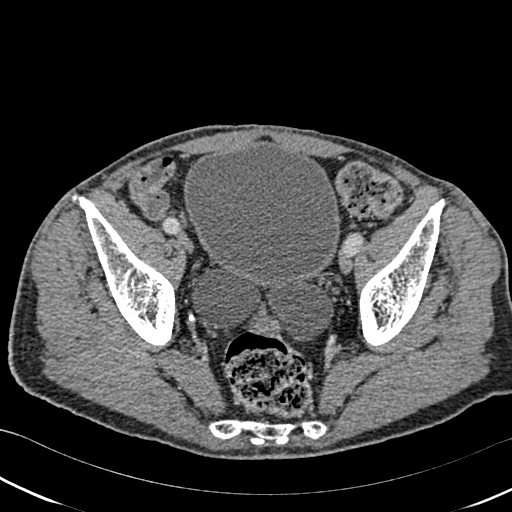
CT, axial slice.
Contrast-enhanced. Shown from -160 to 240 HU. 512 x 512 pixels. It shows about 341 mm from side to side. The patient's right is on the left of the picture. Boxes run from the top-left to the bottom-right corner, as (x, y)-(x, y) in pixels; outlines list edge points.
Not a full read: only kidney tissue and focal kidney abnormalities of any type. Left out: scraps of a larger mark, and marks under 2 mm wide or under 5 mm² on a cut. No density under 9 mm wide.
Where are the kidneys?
No kidney is on this slice, which lies about 14 cm below the level of the kidneys.
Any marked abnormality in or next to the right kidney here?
No.
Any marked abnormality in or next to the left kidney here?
No.